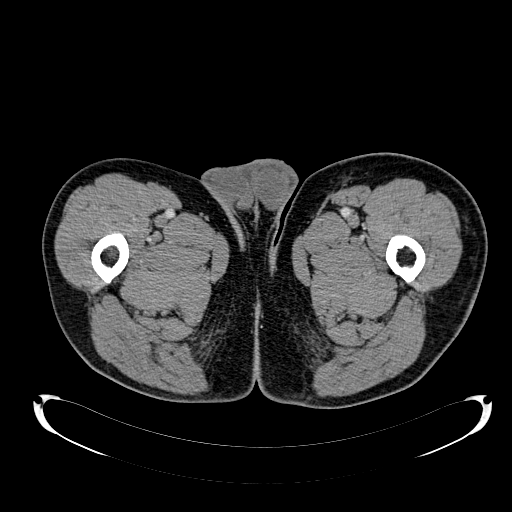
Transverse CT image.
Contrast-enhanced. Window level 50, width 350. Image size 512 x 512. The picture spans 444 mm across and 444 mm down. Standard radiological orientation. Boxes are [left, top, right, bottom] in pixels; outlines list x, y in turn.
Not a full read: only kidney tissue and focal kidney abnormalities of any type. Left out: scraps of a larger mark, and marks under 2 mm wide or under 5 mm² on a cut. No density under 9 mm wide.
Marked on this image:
This slice is about 27 cm below the level of the kidneys and shows no kidney.